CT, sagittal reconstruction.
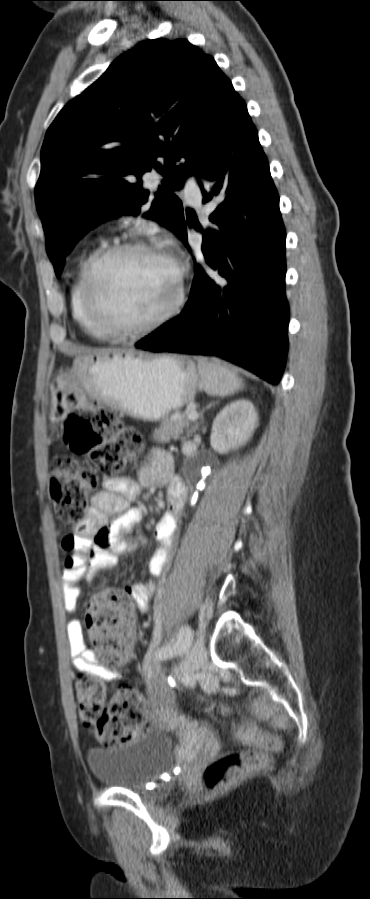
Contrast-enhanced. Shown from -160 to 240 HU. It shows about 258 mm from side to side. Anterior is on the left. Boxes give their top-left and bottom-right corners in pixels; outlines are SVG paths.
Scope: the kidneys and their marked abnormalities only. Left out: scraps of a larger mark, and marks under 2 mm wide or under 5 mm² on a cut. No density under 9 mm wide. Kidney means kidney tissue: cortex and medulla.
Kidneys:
Left kidney tissue: outline M240 398H245L252 402L257 410V426L252 437L245 445L234 450H231L227 454H220L213 448L210 443L213 422L223 407Z.
No focal abnormality is recorded in the left kidney on this cut.